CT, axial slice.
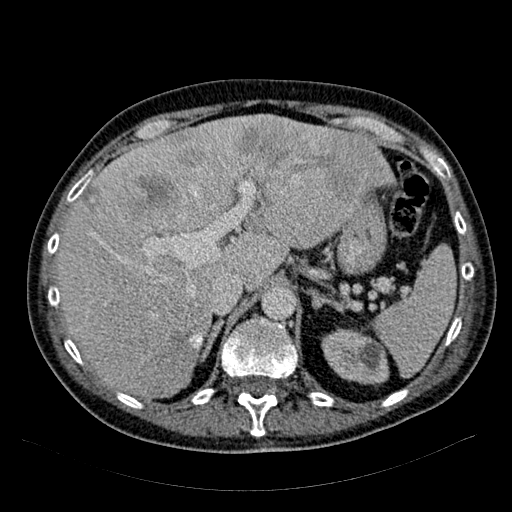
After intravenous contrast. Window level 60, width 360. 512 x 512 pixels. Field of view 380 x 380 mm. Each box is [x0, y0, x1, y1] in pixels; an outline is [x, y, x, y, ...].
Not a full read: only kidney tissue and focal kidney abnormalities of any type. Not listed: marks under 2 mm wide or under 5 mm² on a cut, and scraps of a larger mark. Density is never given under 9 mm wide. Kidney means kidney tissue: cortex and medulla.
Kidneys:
The right kidney is not seen on this cut. Left kidney tissue: outline [339, 330, 348, 330, 354, 333, 362, 334, 372, 342, 367, 344, 363, 349, 360, 348, 360, 353, 358, 355, 358, 359, 364, 363, 369, 369, 373, 371, 375, 370, 379, 364, 380, 354, 381, 352, 384, 352, 388, 366, 388, 376, 384, 381, 380, 383, 371, 384, 350, 382, 342, 378, 340, 373, 328, 364, 323, 350, 323, 341, 329, 335]; the slice crosses its upper pole.
Focal abnormality of the left kidney, lateral part, 22 x 17 mm, at [357, 340, 383, 372]; attenuation near 5 HU, near water density.